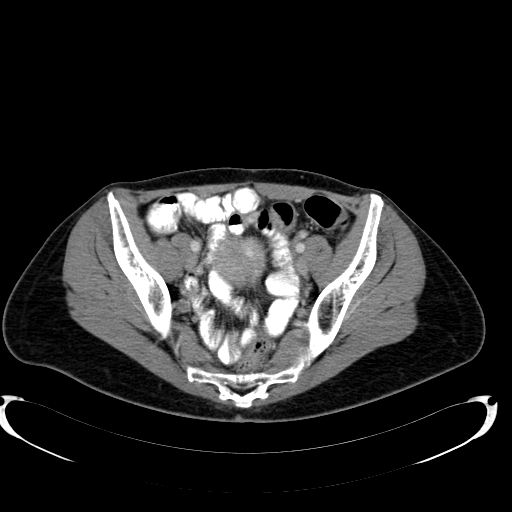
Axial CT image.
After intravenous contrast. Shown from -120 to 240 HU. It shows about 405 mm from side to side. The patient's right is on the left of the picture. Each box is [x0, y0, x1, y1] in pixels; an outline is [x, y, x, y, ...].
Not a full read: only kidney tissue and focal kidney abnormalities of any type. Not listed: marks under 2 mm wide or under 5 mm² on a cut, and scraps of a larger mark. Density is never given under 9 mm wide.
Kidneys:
No kidney is on this slice, which lies about 11 cm below the level of the kidney.